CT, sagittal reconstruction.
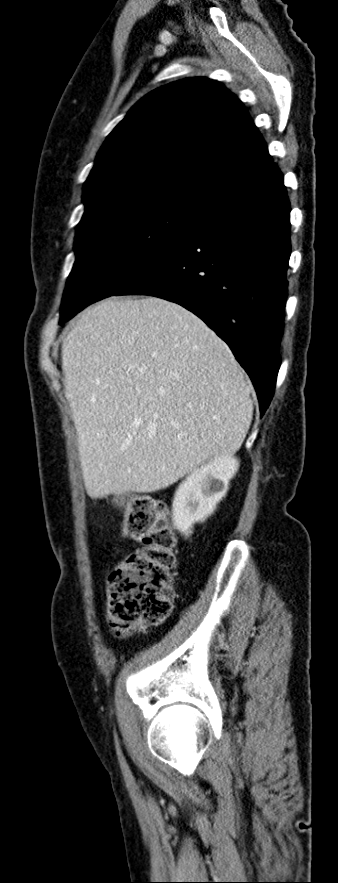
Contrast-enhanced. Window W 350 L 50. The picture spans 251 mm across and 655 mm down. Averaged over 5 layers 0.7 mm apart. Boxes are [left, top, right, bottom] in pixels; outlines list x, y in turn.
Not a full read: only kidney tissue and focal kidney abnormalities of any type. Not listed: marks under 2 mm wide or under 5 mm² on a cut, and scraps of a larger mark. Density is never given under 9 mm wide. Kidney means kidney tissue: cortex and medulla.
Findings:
Right kidney tissue: [171, 452, 241, 536].
Abnormality of the right kidney, posterior interpolar region, 16 mm, at [202, 477, 225, 494]; average density 25 HU, hypodense to the adjacent parenchyma (140 HU).